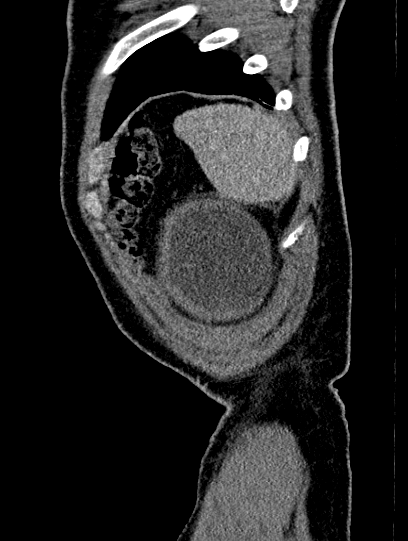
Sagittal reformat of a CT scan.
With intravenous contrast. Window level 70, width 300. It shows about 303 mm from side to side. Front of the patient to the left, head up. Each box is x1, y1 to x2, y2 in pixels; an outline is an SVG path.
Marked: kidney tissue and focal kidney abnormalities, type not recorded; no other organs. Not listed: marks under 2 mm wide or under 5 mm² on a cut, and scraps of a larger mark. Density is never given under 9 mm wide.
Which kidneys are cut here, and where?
No left kidney tissue is outlined on this cut, only the abnormality.
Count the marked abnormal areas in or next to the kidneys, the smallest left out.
One.
- The left kidney has an abnormality of 9.4 x 8.2 cm, outline M201 198L215 200L240 211L256 226L261 228L265 239L269 243V265L272 269L273 278L266 295L259 298L256 302L255 307L247 316L241 318H202L194 312L187 311L182 308L162 278V274L166 268L167 264L161 254V247L164 242V232L166 230L167 225L169 221L184 205Z; average density 15 HU.